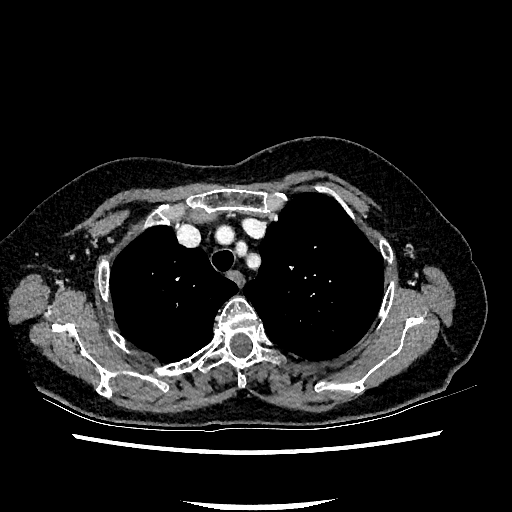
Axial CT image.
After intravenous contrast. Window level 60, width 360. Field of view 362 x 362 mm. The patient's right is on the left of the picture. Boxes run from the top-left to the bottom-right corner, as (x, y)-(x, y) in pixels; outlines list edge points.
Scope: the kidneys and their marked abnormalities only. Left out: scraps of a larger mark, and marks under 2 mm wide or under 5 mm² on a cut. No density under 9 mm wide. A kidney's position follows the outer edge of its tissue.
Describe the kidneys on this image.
No kidney is on this slice, which lies about 22 cm above the level of the kidneys.